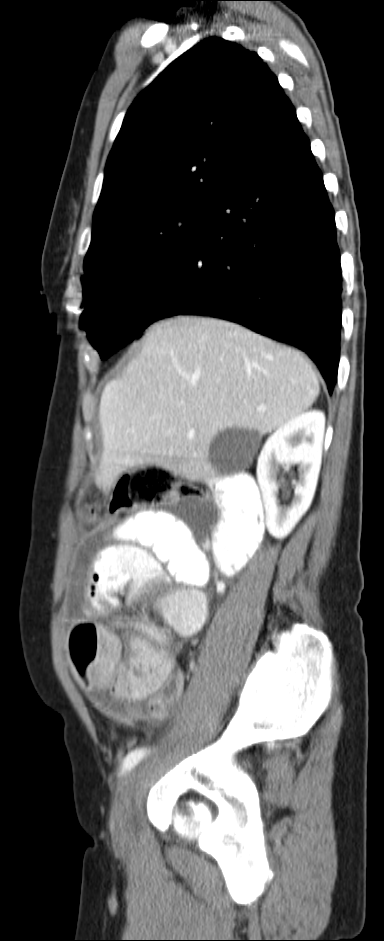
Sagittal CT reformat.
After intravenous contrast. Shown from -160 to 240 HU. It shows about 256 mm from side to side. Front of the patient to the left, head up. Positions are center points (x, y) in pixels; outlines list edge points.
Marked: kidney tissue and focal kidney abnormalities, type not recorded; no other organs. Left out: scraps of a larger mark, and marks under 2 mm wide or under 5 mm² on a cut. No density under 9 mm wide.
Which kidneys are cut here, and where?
Right kidney tissue: outline (311, 410) (318, 410) (322, 412) (325, 415) (326, 425) (324, 431) (322, 460) (315, 488) (315, 493) (310, 506) (291, 533) (285, 538) (275, 538) (267, 529) (266, 526) (265, 506) (259, 482) (257, 479) (258, 457) (268, 442) (269, 437) (300, 414).
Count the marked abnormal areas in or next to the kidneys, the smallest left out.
None.
No focal abnormality is recorded in the right kidney on this cut.